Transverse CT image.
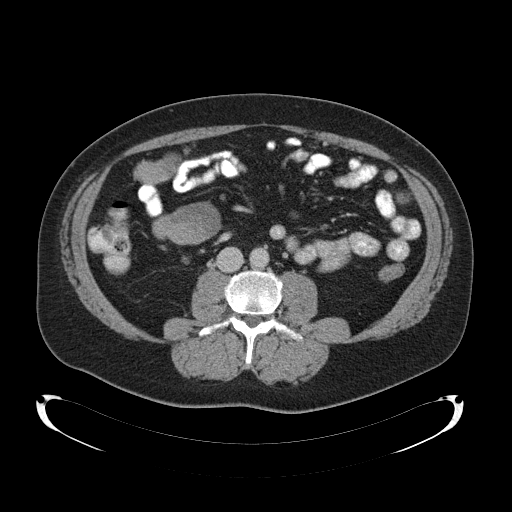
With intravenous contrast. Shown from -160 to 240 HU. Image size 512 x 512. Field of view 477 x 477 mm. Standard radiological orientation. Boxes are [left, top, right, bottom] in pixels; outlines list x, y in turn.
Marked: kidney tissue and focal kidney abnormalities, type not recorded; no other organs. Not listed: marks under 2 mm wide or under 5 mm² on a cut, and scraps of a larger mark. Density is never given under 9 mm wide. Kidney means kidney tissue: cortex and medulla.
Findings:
No kidney is on this slice, which lies less than 3 cm below the level of the kidneys.